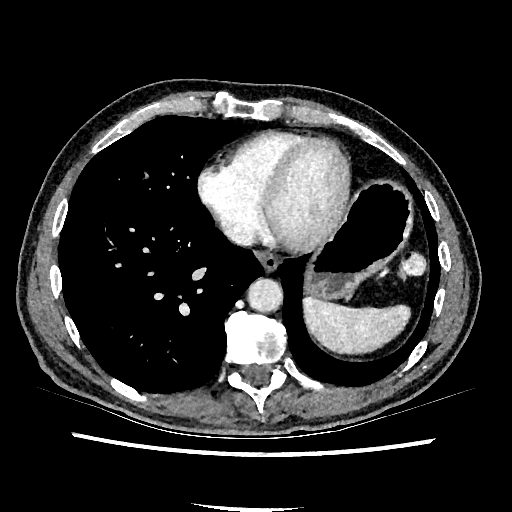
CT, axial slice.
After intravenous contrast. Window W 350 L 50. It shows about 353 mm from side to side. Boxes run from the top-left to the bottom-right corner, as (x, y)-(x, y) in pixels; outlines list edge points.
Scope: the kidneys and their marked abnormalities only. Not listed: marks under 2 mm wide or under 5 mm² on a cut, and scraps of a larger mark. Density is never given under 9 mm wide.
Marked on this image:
This slice is about 5 cm above the level of the kidneys and shows no kidney.